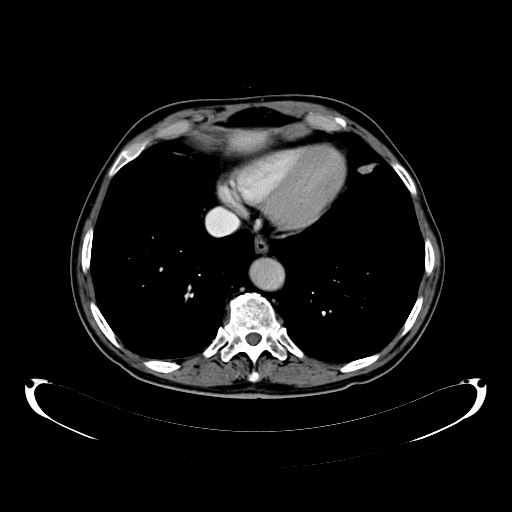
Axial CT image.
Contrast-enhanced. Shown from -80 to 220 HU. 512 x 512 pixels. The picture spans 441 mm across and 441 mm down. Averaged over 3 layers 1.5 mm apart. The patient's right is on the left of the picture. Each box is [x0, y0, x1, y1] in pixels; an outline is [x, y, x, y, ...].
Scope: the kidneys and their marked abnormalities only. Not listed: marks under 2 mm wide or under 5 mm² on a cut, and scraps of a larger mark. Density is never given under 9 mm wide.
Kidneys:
No kidney is on this slice, which lies roughly 5 cm above the level of the kidneys.